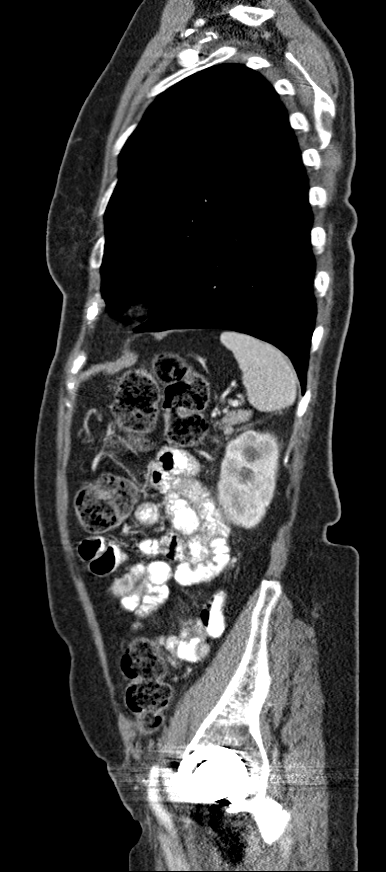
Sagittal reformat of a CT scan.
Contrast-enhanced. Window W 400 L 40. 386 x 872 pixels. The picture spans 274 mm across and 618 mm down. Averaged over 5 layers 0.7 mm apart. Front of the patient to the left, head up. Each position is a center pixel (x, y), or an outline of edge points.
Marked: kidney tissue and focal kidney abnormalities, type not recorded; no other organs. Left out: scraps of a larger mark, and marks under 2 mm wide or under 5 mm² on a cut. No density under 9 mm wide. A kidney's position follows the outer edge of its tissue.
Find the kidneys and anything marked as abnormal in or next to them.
Left kidney tissue: outline (248, 429) (252, 429) (260, 433) (267, 433) (272, 435) (278, 443) (279, 460) (278, 469) (276, 473) (275, 492) (273, 494) (271, 503) (267, 508) (264, 517) (258, 525) (250, 529) (246, 529) (237, 526) (228, 520) (223, 508) (217, 500) (217, 484) (227, 444) (242, 432).
No abnormality is recorded in the left kidney on this cut.